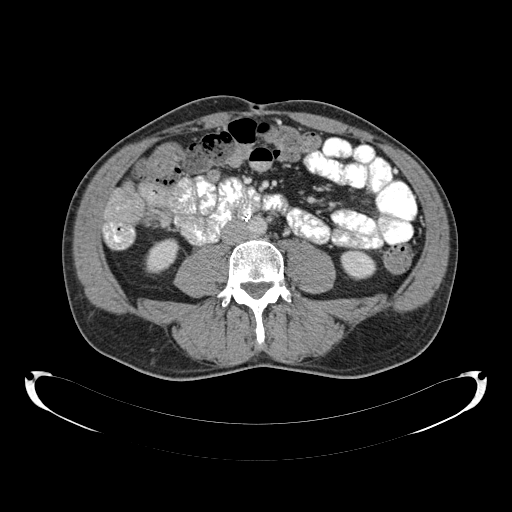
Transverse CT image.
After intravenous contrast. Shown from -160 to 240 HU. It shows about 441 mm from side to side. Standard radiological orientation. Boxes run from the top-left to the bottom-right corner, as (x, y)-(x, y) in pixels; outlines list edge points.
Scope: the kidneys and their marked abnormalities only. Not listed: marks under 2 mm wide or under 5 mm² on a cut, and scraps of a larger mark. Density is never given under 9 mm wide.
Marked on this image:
Right kidney tissue: outline (165, 239) (176, 240) (176, 242) (179, 245) (178, 254) (176, 255) (176, 258) (170, 267) (165, 269) (164, 271) (162, 271) (160, 273) (151, 273) (147, 271) (146, 268) (147, 255) (149, 254) (151, 248) (154, 245) (158, 243) (159, 241); the slice crosses its lower pole. Left kidney tissue: outline (348, 251) (360, 251) (368, 254) (374, 260) (376, 265) (374, 274) (367, 277) (366, 279) (354, 279) (353, 277) (348, 275) (344, 268) (342, 267) (341, 262) (342, 254); the slice crosses its lower pole.
No focal abnormality is marked in either kidney on this image.